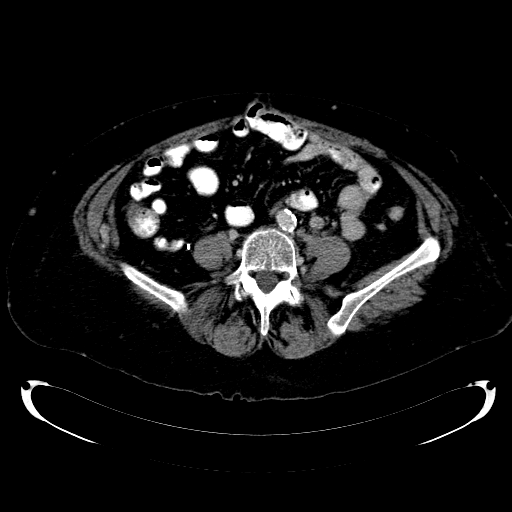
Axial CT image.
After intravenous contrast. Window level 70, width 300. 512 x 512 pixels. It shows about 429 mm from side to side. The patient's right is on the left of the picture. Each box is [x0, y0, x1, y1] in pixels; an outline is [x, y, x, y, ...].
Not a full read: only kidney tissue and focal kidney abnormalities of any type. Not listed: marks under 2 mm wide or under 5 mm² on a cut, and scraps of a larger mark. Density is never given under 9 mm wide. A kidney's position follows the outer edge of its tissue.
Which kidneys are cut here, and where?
The slice lies below the level of the kidney, by about 4 cm; no kidney tissue is cut.
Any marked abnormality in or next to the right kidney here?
No.
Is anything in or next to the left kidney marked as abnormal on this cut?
No.